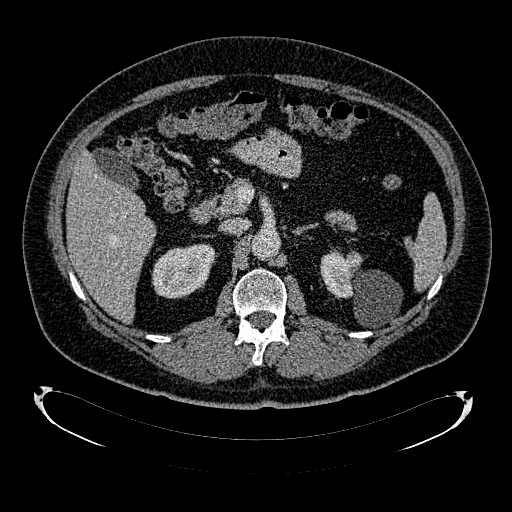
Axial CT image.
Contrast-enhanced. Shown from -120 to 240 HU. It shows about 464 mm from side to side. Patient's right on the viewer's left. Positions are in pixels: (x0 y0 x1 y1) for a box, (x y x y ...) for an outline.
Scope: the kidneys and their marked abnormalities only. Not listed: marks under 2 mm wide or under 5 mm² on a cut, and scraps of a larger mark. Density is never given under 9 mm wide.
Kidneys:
The right renal parenchyma is at (150 242 217 300), at the level of its upper pole. Left kidney tissue: outline (329 253 340 253 347 259 352 254 359 254 362 259 361 268 354 274 351 280 353 288 352 288 354 289 353 295 351 297 340 298 330 292 325 285 324 280 322 278 321 259 324 255).
54 by 49 mm focal lesion of the left kidney, posterolateral part, outline (361 270 379 270 384 272 398 283 402 289 403 296 399 312 392 322 388 322 380 327 373 328 361 325 355 317 354 307 357 305 354 304 355 298 353 293 355 293 356 291 352 289 355 276); mean about 0 HU, near water density, hypodense to the adjacent parenchyma (85 HU).
No focal abnormality is marked in the right kidney on this image.